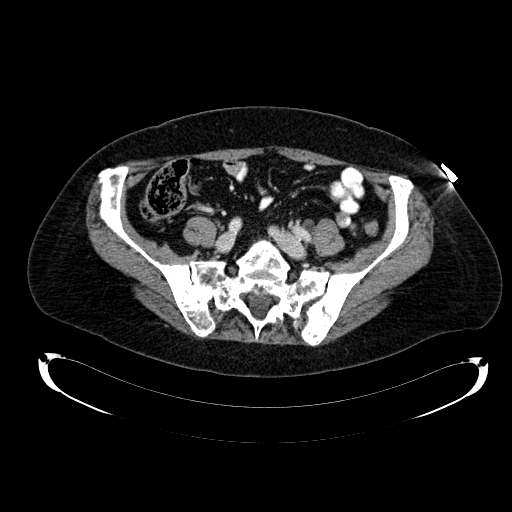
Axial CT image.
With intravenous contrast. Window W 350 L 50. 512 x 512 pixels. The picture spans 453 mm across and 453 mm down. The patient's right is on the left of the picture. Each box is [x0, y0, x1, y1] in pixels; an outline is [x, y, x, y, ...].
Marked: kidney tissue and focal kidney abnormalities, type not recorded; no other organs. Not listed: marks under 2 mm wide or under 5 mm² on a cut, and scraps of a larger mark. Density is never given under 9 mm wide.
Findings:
The slice lies below the level of the kidneys, by about 5 cm; no kidney tissue is cut.